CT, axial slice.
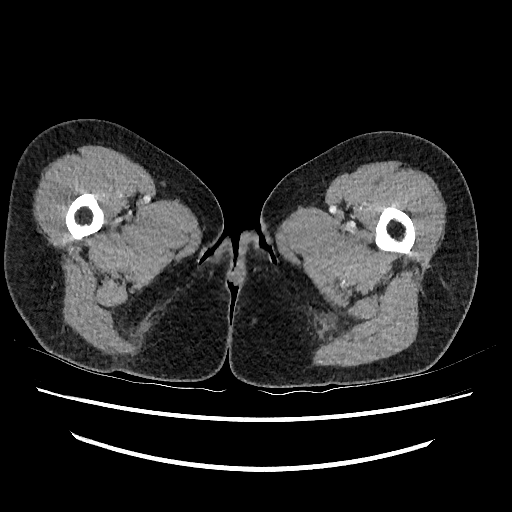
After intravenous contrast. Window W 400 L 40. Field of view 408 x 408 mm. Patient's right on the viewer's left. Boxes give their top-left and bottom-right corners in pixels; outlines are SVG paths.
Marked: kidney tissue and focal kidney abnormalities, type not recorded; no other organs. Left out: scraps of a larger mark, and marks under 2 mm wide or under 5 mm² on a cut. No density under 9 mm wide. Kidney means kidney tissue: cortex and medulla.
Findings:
No kidney is on this slice, which lies about 28 cm below the level of the kidneys.